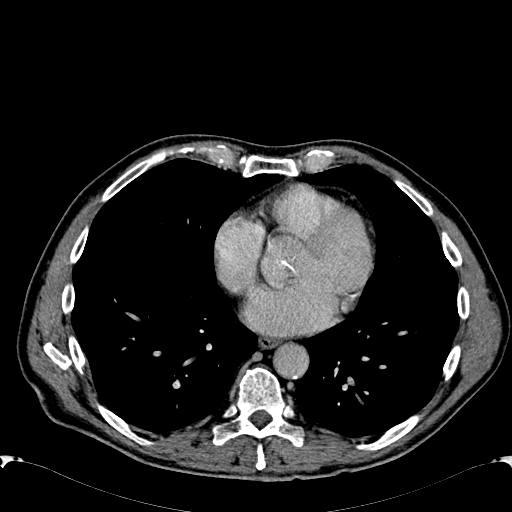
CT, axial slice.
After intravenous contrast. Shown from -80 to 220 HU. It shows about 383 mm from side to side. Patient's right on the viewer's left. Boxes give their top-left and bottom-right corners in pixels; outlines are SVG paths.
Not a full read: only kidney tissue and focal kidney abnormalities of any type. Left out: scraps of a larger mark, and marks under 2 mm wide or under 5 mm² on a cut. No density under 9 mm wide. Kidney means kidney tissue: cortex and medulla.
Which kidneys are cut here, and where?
No kidney is on this slice, which lies about 8 cm above the level of the kidneys.
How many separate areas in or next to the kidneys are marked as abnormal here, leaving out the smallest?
None.